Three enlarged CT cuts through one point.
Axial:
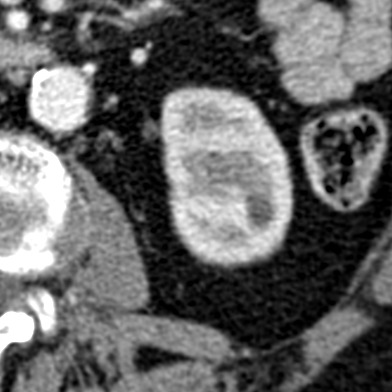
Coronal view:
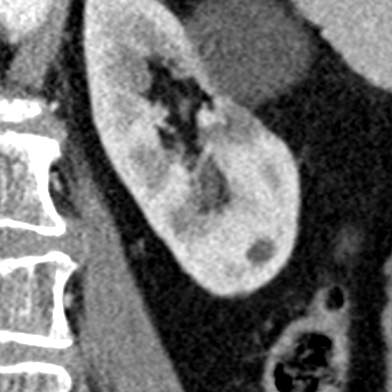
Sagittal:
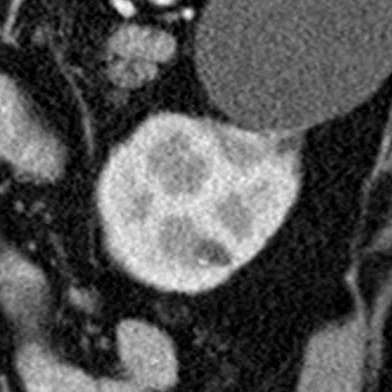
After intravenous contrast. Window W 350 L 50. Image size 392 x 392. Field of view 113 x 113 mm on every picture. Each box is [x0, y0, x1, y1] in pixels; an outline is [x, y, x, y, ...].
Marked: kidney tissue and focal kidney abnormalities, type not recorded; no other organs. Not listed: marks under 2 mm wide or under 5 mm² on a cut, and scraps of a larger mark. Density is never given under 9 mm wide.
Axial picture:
Left kidney tissue: [158, 83, 296, 269].
The left kidney has a focal abnormality of 10 x 9 mm, posterolateral part, at [244, 192, 278, 230].
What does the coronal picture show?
Left kidney tissue: outline [85, 0, 155, 0, 188, 28, 191, 34, 191, 50, 195, 65, 210, 80, 229, 92, 238, 102, 253, 112, 258, 120, 272, 131, 288, 149, 298, 169, 298, 232, 290, 256, 283, 267, 266, 284, 251, 292, 230, 297, 214, 294, 198, 284, 186, 272, 165, 241, 151, 226, 141, 207, 111, 164, 99, 142, 99, 135, 92, 120, 92, 106, 87, 85, 87, 71, 82, 43].
Left renal focal abnormality, at [187, 0, 312, 101]; cut off by the picture's edge. Focal abnormality of the left kidney, lateral part, 9 x 7 mm, at [244, 236, 277, 267].
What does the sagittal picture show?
Left kidney tissue: outline [166, 112, 188, 113, 194, 117, 203, 115, 223, 124, 228, 123, 226, 118, 232, 115, 249, 128, 262, 131, 289, 131, 298, 135, 296, 141, 298, 190, 282, 224, 256, 257, 234, 271, 222, 283, 199, 293, 162, 290, 145, 284, 130, 274, 110, 252, 98, 205, 99, 181, 112, 154, 125, 144, 131, 135, 148, 119].
Focal abnormality of the left kidney, 11 x 7 mm, at [192, 236, 233, 267]. Focal abnormality of the left kidney, outline [211, 0, 391, 0, 391, 69, 365, 102, 344, 114, 299, 131, 260, 131, 251, 128, 228, 114, 211, 99, 195, 64, 199, 27]; cut off by the picture's edge.
Axial [244, 192, 278, 230], coronal [244, 236, 277, 267] and sagittal [192, 236, 233, 267] show the same focal abnormality: left kidney, transverse 9 mm, AP 11 mm, craniocaudal 8 mm.